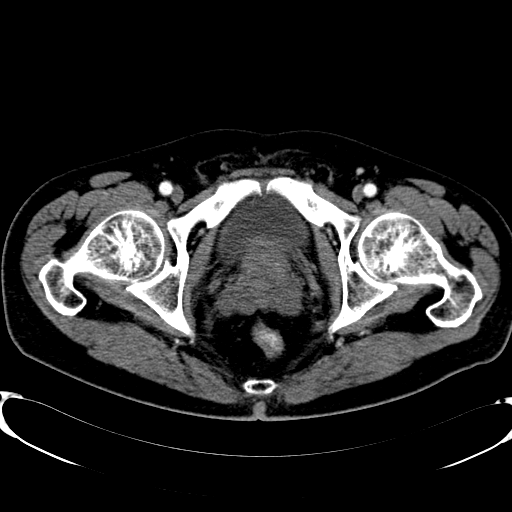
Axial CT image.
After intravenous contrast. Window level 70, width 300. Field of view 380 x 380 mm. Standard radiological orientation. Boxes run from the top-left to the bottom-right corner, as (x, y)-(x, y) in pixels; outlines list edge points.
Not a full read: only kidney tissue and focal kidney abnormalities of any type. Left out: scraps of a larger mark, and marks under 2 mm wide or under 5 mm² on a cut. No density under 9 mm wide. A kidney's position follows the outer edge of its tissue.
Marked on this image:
The slice lies below the level of the kidneys, by about 20 cm; no kidney tissue is cut.